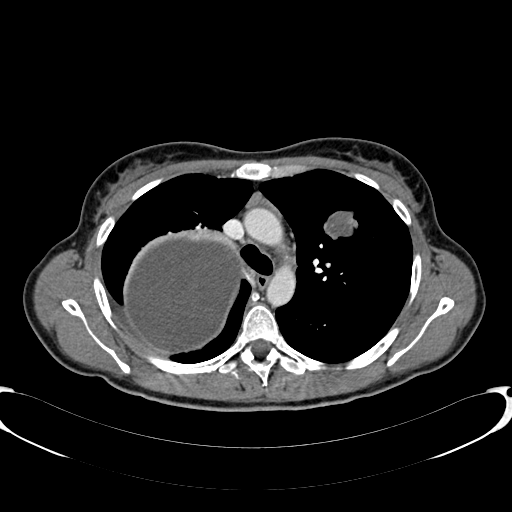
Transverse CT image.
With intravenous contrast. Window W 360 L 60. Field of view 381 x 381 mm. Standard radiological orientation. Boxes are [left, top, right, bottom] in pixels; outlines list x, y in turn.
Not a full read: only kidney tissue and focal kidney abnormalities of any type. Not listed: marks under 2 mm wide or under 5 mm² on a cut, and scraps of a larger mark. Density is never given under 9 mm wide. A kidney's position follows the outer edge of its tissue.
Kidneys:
No kidney is on this slice, which lies about 17 cm above the level of the kidneys.